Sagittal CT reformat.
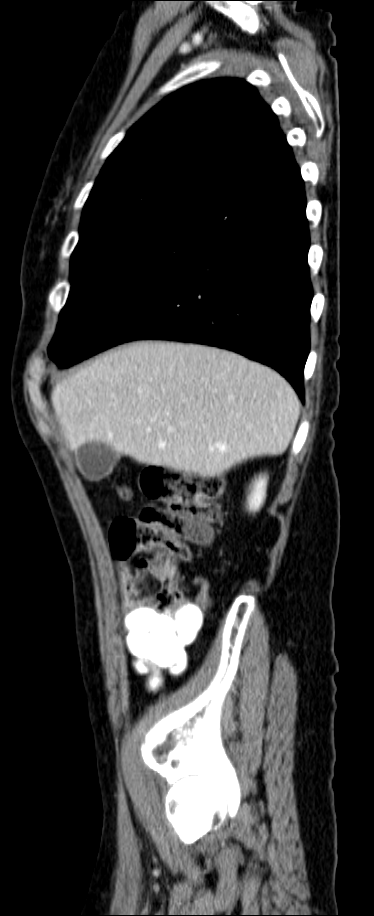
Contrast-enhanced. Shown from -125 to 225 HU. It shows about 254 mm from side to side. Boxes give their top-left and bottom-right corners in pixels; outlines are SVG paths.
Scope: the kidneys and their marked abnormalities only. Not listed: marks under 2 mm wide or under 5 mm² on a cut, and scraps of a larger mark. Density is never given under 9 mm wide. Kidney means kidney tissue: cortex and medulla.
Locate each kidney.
The right renal parenchyma is at x1=243 y1=473 x2=269 y2=512.
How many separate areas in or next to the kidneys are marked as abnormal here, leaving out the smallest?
None.
No focal abnormality is marked in the right kidney on this image.